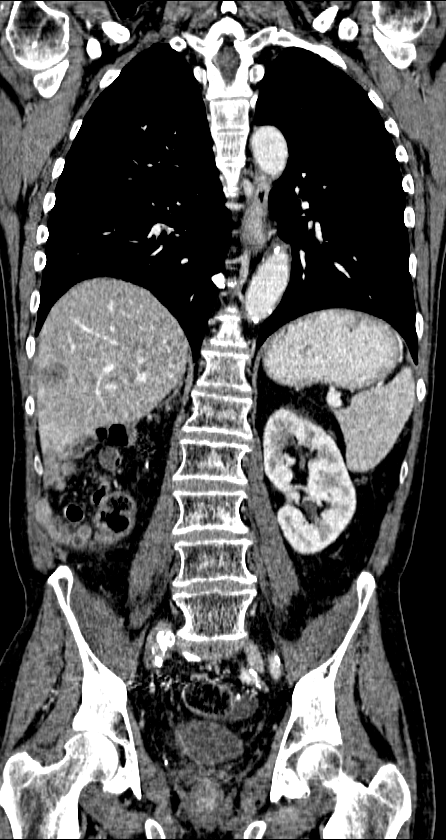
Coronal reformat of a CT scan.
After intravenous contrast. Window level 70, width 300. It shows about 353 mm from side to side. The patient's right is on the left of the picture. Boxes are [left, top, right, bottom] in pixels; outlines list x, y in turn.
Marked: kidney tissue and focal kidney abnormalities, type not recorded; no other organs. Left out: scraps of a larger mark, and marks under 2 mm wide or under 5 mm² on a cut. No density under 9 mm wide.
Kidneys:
The right renal fossa holds no kidney. Left kidney [262, 406, 358, 556].